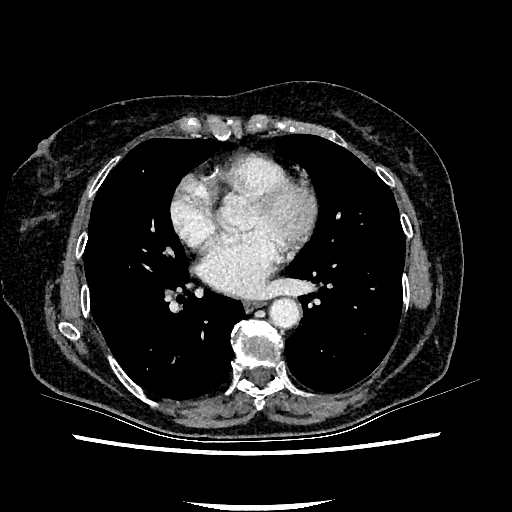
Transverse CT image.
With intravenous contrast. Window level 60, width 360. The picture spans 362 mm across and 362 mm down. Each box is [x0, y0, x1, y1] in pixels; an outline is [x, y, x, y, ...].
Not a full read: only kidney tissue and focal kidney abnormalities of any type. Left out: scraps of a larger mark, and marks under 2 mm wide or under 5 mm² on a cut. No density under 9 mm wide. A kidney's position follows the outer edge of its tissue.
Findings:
The slice lies above the level of the kidneys, by about 11 cm; no kidney tissue is cut.